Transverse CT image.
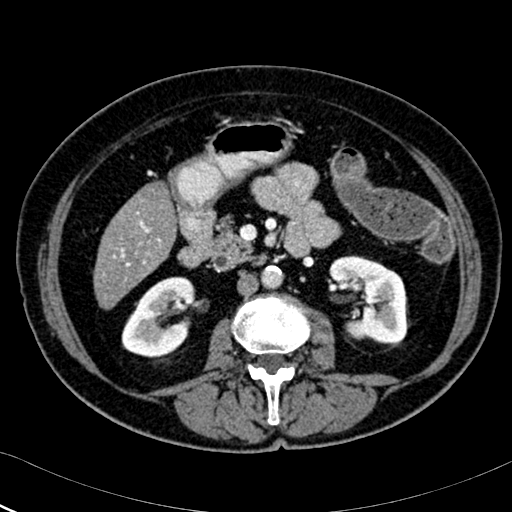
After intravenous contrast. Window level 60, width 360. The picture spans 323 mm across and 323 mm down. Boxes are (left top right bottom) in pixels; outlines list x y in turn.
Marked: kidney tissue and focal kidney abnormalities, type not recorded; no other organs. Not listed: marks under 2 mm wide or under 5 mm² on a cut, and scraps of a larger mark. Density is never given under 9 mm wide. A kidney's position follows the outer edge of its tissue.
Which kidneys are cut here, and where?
Right kidney (120 276 197 358), cut through its mid portion. Left kidney tissue: (329 255 409 344), cut through its mid portion.
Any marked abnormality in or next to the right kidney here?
No. The right kidney shows no marked focal lesion here.
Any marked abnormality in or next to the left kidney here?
No. The left kidney shows no marked focal lesion here.